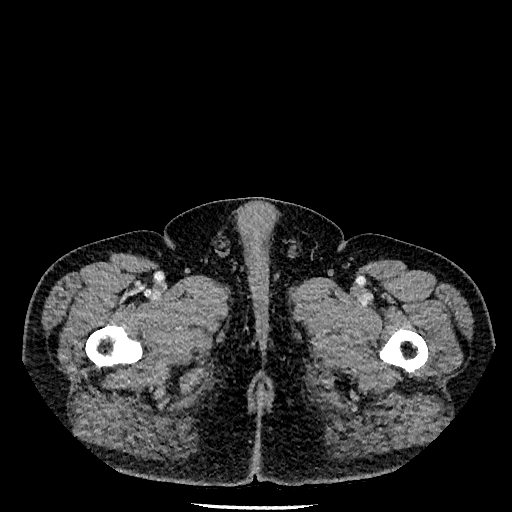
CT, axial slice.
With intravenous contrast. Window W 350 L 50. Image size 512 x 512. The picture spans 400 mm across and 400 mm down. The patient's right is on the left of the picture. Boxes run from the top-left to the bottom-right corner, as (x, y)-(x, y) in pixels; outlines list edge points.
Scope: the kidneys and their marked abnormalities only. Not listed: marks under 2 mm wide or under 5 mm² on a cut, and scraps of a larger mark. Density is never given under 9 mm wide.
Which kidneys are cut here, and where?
This slice is about 23 cm below the level of the kidney and shows no kidney.
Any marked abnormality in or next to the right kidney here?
No.
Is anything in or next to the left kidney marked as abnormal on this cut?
No.